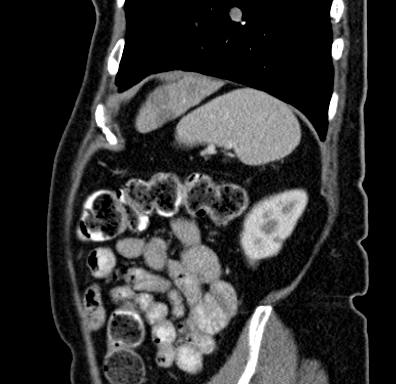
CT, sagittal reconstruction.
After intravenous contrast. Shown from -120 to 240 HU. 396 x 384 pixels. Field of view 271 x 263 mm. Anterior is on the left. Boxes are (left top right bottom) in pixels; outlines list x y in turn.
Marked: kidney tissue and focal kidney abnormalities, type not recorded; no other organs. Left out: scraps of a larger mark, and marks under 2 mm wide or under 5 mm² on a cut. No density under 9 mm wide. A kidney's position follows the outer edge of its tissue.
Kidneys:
Left kidney tissue: (240 186 309 264).
No focal lesion is recorded in the left kidney on this cut.